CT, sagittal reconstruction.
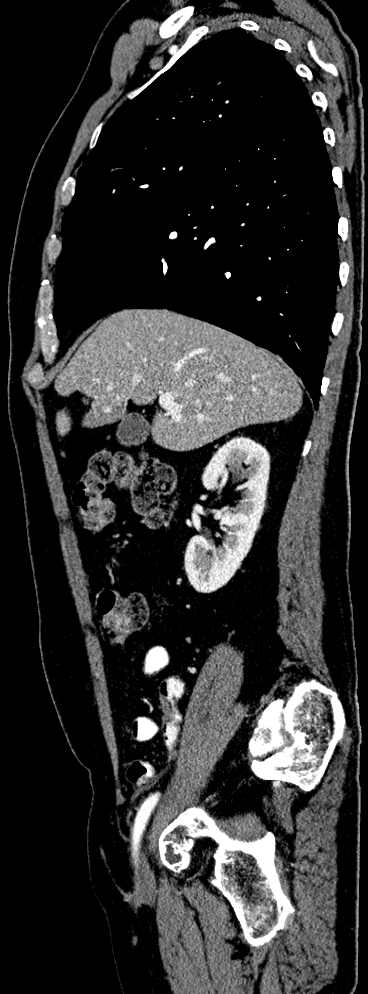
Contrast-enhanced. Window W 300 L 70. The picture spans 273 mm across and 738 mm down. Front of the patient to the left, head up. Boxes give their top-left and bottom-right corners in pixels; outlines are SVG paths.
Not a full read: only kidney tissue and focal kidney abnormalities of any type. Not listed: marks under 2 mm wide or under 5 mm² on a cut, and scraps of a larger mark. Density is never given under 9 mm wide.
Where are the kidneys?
Right kidney tissue: outline M237 437H247L253 440L260 446H262L269 454V478L267 480L265 509L263 511L262 519L259 523L257 533L254 537L253 544L235 575L229 582L219 590L212 593H200L192 587L185 570L186 549L193 536H202L210 543L216 545L218 548L222 546L223 539L226 534L222 524L223 515L228 510L239 503L243 493L244 484L247 481V467L243 464L239 468L232 470L228 473L227 476H224L219 480L220 486L213 490H209L204 486L203 474L208 463L211 461L217 451L228 441Z.
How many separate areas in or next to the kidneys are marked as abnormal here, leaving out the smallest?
None.
No focal abnormality is marked in the right kidney on this image.